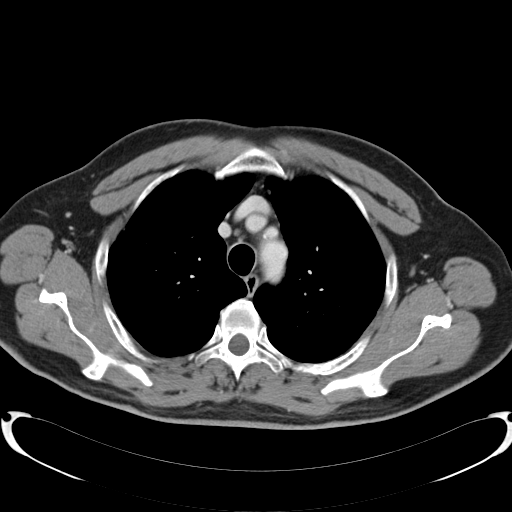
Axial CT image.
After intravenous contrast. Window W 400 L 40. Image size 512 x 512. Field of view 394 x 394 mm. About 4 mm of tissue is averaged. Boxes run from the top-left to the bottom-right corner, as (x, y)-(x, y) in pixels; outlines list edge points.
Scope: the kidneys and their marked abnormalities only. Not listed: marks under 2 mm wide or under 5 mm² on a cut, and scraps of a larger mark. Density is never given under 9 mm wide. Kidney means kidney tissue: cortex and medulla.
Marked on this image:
This slice is about 21 cm above the level of the kidneys and shows no kidney.